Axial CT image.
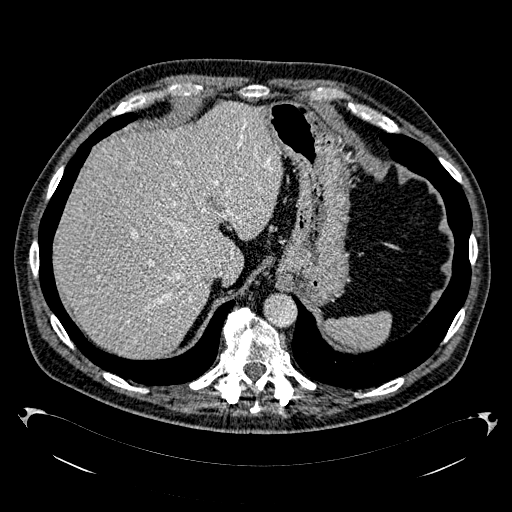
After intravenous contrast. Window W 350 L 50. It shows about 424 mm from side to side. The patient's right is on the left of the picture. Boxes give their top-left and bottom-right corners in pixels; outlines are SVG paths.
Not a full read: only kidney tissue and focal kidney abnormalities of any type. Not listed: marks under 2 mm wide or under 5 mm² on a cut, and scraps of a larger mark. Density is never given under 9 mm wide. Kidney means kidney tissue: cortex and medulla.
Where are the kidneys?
The slice lies above the level of the kidney, by about 4 cm; no kidney tissue is cut.
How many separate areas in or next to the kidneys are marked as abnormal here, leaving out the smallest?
None.